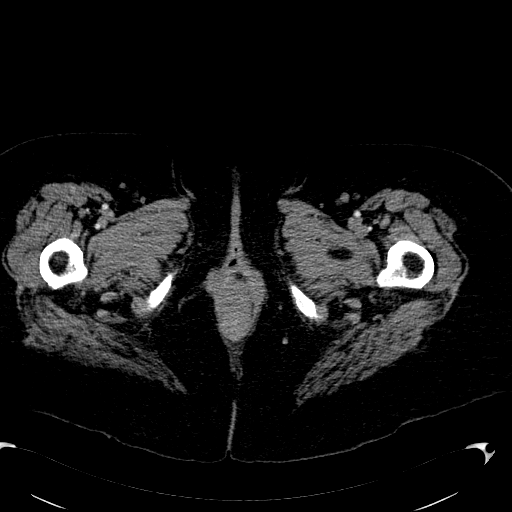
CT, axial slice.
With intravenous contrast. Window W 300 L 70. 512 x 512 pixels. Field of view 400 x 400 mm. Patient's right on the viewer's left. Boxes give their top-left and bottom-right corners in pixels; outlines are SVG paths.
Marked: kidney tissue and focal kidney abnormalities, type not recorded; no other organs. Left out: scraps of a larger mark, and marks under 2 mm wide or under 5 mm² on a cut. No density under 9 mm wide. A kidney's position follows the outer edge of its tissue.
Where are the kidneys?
The slice lies below the level of the kidneys, by about 24 cm; no kidney tissue is cut.
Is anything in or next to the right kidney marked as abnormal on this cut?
No.
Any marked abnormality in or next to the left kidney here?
No.